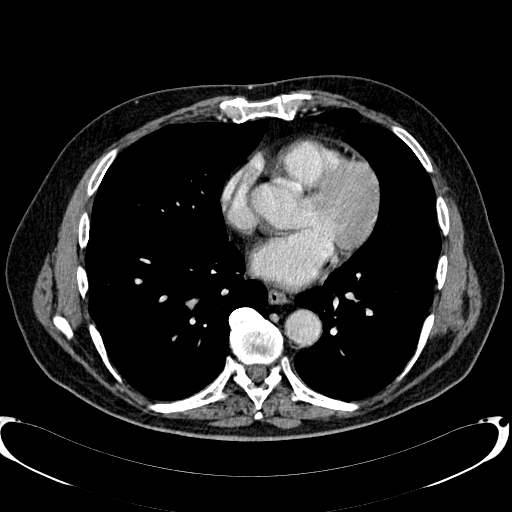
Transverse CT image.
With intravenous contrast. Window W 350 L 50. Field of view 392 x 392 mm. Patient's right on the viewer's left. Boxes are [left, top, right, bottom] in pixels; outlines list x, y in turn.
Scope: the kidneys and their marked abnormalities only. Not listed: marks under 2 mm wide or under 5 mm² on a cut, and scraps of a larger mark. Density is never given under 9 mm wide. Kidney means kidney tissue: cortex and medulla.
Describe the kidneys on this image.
No kidney is on this slice, which lies about 10 cm above the level of the kidneys.